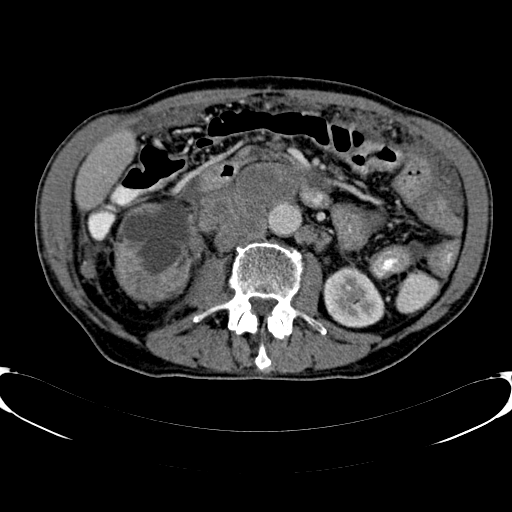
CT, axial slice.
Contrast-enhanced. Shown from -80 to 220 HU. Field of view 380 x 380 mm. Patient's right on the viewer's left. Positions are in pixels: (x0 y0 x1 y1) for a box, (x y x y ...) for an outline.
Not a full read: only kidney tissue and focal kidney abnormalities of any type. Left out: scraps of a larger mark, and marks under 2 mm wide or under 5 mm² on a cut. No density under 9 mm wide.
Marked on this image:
Right kidney tissue: (113 200 192 303). Left kidney tissue: (321 265 387 329); the slice crosses its lower pole.
Focal abnormality of the right kidney, at (116 237 124 244); under 5 mm on this cut.